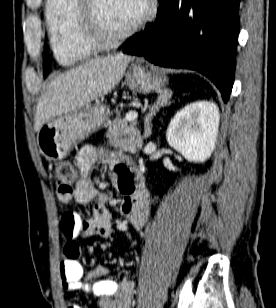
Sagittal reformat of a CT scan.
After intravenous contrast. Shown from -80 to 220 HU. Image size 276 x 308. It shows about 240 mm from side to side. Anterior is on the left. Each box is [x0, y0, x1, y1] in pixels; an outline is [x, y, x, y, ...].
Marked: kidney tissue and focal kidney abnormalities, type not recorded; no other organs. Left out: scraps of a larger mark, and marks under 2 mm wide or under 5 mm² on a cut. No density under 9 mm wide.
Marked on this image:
Left kidney [165, 98, 223, 164].
No abnormality is recorded in the left kidney on this cut.